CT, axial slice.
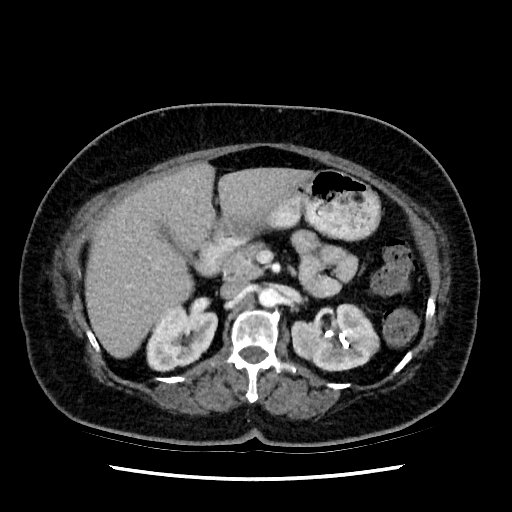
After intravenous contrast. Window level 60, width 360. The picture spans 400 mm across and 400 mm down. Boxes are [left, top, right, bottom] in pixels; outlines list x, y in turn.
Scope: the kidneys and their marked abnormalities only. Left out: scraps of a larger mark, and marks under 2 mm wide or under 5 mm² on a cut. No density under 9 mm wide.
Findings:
Right kidney tissue: outline [178, 306, 183, 307, 188, 315, 201, 312, 214, 313, 218, 317, 218, 326, 216, 327, 214, 337, 212, 338, 210, 346, 206, 349, 205, 352, 201, 354, 198, 360, 188, 365, 174, 367, 169, 371, 160, 372, 152, 369, 148, 365, 148, 340, 150, 339, 152, 332, 154, 331, 154, 328, 161, 317, 172, 308]. Left kidney tissue: outline [343, 303, 356, 306, 364, 312, 364, 314, 370, 320, 372, 328, 378, 335, 379, 347, 374, 355, 364, 365, 353, 367, 352, 369, 348, 370, 324, 370, 316, 366, 310, 360, 307, 360, 306, 358, 298, 355, 293, 346, 292, 326, 296, 321, 305, 321, 306, 323, 312, 323, 313, 325, 319, 324, 319, 333, 324, 340, 329, 343, 329, 346, 331, 348, 349, 349, 352, 347, 352, 341, 351, 339, 349, 342, 348, 336, 340, 328, 337, 317, 337, 308, 339, 305, 342, 305].
No lesion is recorded in either kidney on this cut.